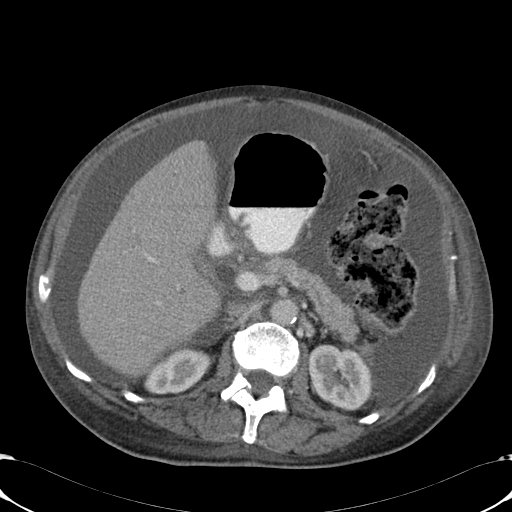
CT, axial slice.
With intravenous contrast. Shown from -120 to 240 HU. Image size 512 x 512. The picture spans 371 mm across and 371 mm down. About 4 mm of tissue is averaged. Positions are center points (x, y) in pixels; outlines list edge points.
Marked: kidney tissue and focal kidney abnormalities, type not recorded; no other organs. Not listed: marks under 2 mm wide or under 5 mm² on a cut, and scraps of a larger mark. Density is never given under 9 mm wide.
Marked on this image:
Right kidney tissue: outline (182, 351) (200, 352) (210, 359) (210, 364) (208, 365) (206, 373) (200, 379) (200, 381) (197, 382) (192, 388) (187, 389) (186, 391) (181, 393) (165, 393) (164, 395) (159, 395) (158, 393) (150, 393) (146, 389) (145, 385) (146, 380) (148, 379) (150, 371) (157, 364) (163, 362) (174, 353); the slice crosses its upper pole. Left kidney tissue: outline (326, 345) (341, 350) (352, 351) (360, 356) (367, 364) (369, 369) (369, 395) (360, 407) (356, 409) (345, 409) (334, 405) (327, 401) (314, 386) (310, 374) (310, 353) (311, 354) (316, 348), at the level of its upper pole.
No focal abnormality is recorded in either kidney on this cut.